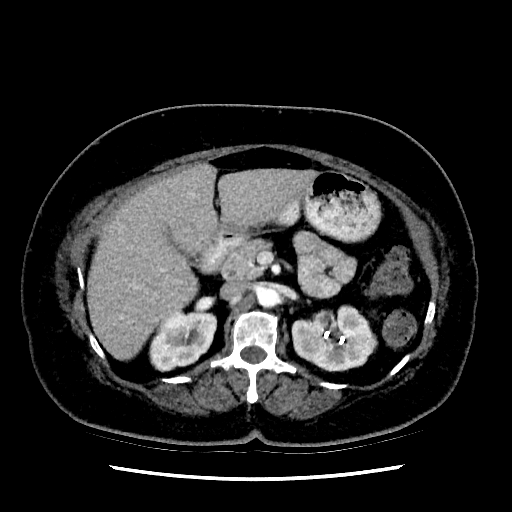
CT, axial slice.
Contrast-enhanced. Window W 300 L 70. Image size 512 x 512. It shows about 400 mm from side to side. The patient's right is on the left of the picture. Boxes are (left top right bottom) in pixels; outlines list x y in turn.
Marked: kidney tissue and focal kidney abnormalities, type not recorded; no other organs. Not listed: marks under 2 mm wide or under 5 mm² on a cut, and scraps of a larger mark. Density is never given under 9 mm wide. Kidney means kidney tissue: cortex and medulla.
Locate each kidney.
Right kidney tissue: outline (175 312 182 312 185 315 190 314 191 312 212 313 210 314 215 316 217 325 210 347 207 349 204 355 199 357 198 360 193 362 191 365 173 367 169 371 161 372 152 364 151 346 161 326 163 325 166 319 168 319). Left kidney tissue: outline (343 306 356 308 365 317 367 324 369 325 371 332 376 340 374 352 367 359 365 364 357 367 352 367 351 369 343 371 328 371 298 355 293 344 292 325 294 321 310 319 315 312 319 311 325 312 329 316 328 326 323 332 319 334 320 341 331 348 345 348 348 346 348 340 346 336 340 332 338 325 338 311 339 308).
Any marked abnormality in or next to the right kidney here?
No. The right kidney shows no marked lesion here.
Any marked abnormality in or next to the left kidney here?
No. The left kidney shows no marked lesion here.